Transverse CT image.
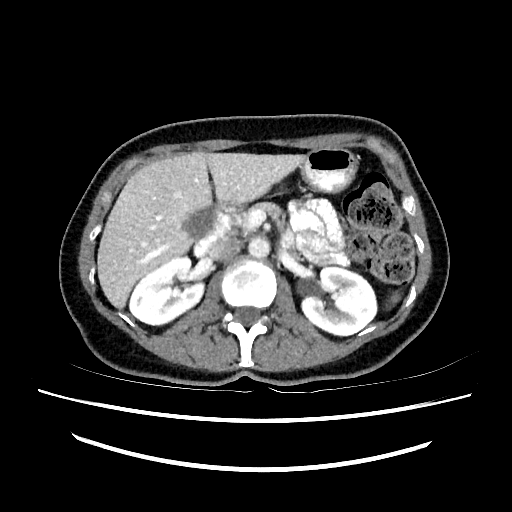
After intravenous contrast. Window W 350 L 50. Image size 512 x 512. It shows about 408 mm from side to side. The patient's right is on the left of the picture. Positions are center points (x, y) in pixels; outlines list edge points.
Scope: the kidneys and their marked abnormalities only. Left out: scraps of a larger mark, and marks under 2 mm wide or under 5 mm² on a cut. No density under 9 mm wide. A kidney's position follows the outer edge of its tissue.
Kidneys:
Right kidney tissue: outline (181, 258) (187, 258) (190, 260) (191, 266) (184, 275) (177, 274) (174, 276) (172, 280) (172, 287) (174, 289) (181, 289) (182, 291) (183, 291) (186, 288) (202, 283) (204, 285) (202, 297) (191, 308) (179, 315) (175, 319) (165, 323) (156, 325) (147, 324) (134, 316) (129, 308) (129, 302) (133, 294) (134, 288) (145, 276) (154, 270) (170, 261), cut through its interpolar region. Left kidney tissue: outline (326, 267) (338, 267) (347, 269) (348, 272) (359, 274) (370, 285) (373, 292) (375, 292) (377, 313) (366, 326) (353, 335) (336, 336) (322, 329) (314, 324) (304, 314) (302, 309) (303, 297) (311, 296) (324, 301) (326, 305) (329, 306) (335, 312) (337, 312) (336, 299) (338, 296) (332, 293) (332, 291) (327, 290) (322, 281) (322, 269); the slice crosses its interpolar region.
No focal abnormality is marked in either kidney on this image.